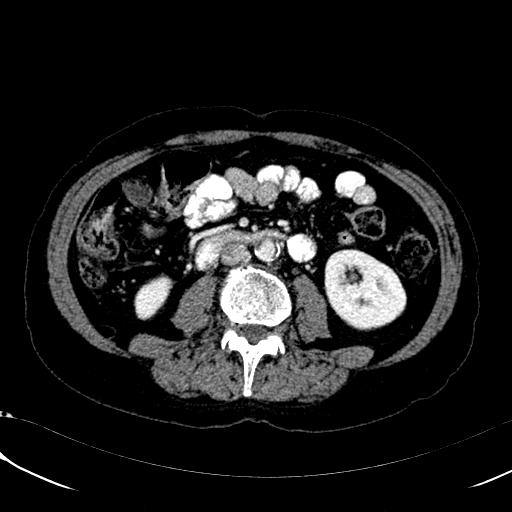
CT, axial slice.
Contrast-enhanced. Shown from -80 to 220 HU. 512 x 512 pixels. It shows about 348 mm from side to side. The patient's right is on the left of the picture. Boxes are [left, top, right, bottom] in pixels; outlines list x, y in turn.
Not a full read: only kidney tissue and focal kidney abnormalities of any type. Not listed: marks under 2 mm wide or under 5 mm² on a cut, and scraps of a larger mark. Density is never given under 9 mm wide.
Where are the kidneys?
The right renal parenchyma is at [134, 276, 174, 322], at the level of its lower third. Left kidney [323, 248, 408, 332], cut through its lower third.
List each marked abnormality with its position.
No focal lesion is recorded in either kidney on this cut.